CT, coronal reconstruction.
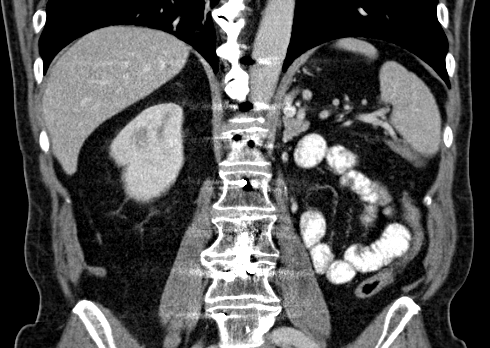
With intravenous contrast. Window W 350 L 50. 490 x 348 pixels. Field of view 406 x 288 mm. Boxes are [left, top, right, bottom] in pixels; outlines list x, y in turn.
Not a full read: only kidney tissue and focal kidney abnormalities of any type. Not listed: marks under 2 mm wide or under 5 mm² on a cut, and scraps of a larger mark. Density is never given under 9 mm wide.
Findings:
The right renal parenchyma is at [108, 99, 185, 202]. The left kidney is not seen on this cut.
No focal abnormality is marked in the right kidney on this image.